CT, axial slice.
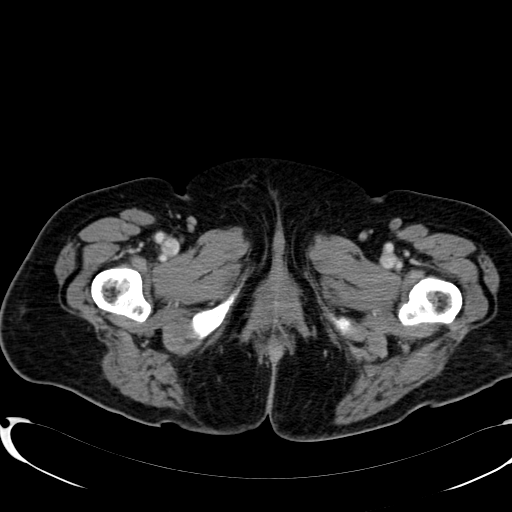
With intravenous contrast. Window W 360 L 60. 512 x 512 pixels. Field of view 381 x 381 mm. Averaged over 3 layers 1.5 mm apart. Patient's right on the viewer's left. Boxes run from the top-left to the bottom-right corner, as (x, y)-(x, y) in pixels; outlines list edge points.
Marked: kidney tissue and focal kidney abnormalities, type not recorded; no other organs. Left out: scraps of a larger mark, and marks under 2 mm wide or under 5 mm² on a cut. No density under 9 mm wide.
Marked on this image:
This slice is about 21 cm below the level of the kidneys and shows no kidney.